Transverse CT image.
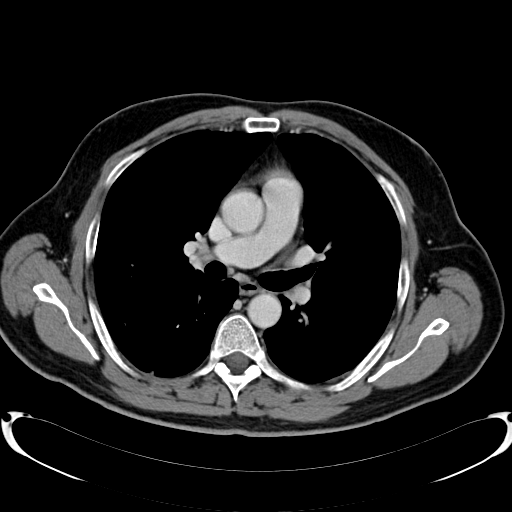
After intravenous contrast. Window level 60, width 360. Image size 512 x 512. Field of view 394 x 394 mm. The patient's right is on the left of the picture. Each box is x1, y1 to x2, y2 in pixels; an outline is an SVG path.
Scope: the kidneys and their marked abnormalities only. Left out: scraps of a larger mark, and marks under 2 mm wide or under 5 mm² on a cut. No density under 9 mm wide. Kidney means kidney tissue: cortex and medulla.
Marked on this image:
The slice lies above the level of the kidneys, by roughly 15 cm; no kidney tissue is cut.